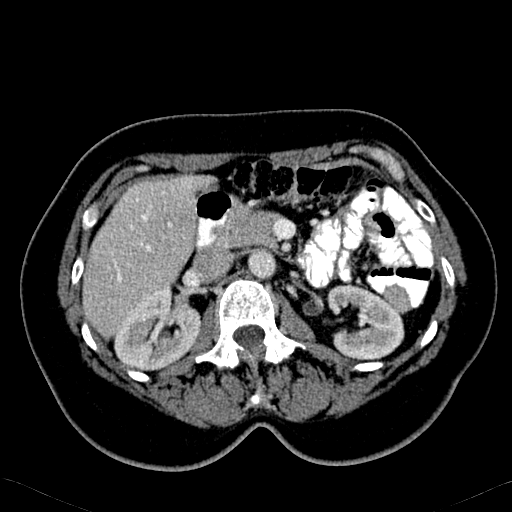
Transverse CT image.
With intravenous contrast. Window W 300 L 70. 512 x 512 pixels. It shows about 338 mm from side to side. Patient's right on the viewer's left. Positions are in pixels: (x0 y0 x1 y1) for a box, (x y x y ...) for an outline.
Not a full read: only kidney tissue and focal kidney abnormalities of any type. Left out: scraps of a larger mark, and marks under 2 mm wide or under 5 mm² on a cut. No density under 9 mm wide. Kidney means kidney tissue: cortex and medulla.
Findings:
The right renal parenchyma is at (113 289 203 372). The left renal parenchyma is at (327 284 407 363).
No focal lesion is recorded in either kidney on this cut.